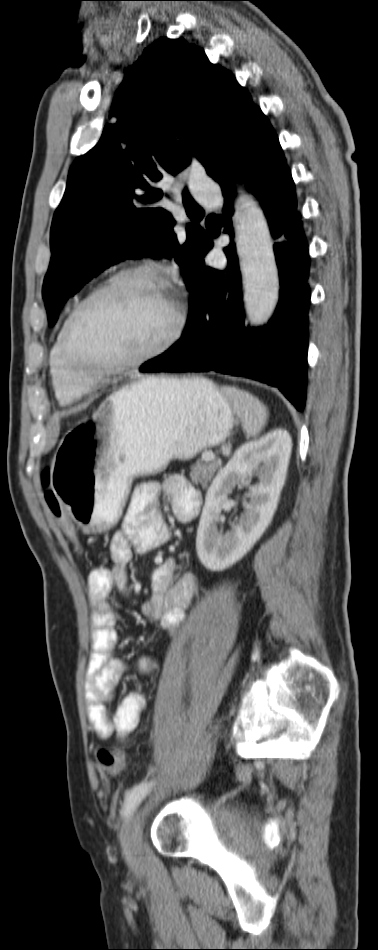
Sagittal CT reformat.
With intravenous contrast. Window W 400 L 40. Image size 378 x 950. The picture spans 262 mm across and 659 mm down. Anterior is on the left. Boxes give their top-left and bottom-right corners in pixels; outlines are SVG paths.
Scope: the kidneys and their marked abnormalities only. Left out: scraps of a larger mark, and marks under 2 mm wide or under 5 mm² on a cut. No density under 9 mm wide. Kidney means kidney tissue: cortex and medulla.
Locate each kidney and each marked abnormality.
Left kidney x1=194 y1=427 x2=294 y2=572.
No focal abnormality is marked in the left kidney on this image.